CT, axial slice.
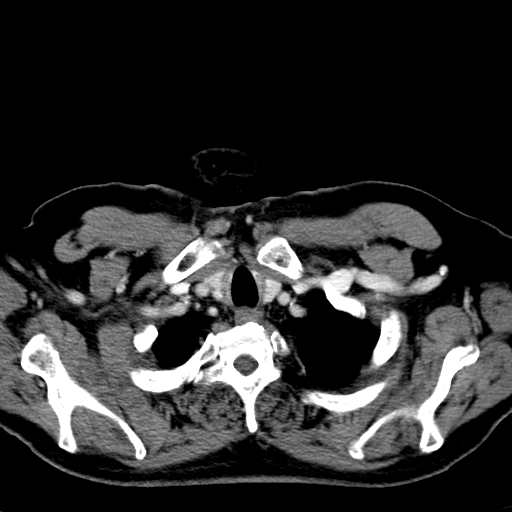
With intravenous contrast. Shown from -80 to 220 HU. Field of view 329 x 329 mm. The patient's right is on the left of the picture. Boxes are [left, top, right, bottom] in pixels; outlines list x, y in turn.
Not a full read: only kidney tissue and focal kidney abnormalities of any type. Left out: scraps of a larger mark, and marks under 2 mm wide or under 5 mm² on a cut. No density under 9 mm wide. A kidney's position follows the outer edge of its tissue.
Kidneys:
The slice lies above the level of the kidneys, by about 21 cm; no kidney tissue is cut.